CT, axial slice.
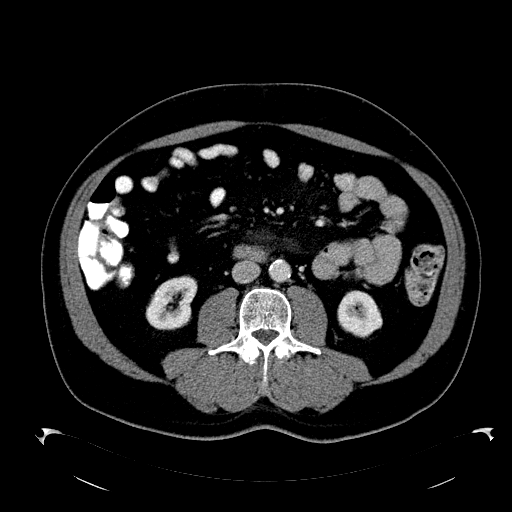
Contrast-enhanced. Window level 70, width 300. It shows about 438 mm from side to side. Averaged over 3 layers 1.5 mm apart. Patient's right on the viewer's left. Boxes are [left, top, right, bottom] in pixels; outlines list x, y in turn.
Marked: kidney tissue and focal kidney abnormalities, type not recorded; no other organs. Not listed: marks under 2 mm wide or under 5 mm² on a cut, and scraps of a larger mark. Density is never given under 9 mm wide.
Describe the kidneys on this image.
Right kidney [146, 274, 199, 330]. Left kidney tissue: [336, 289, 384, 338], at the level of its lower pole.
No focal abnormality is marked in either kidney on this image.